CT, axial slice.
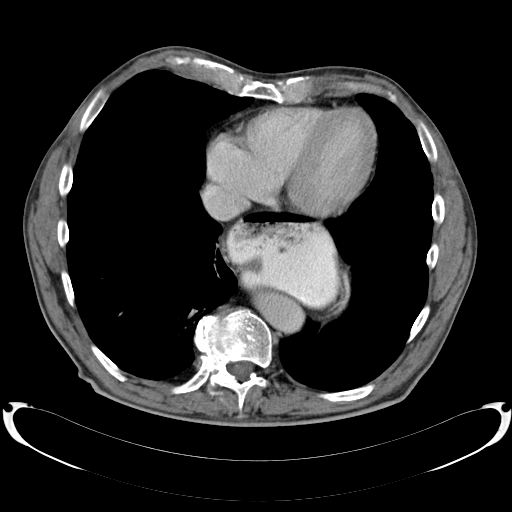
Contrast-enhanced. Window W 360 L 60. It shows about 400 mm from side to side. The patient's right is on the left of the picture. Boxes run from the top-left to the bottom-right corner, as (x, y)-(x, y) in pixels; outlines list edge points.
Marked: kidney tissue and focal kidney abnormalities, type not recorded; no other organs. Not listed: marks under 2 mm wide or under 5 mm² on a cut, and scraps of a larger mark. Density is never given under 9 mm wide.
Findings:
No kidney is on this slice, which lies less than 3 cm above the level of the kidneys.